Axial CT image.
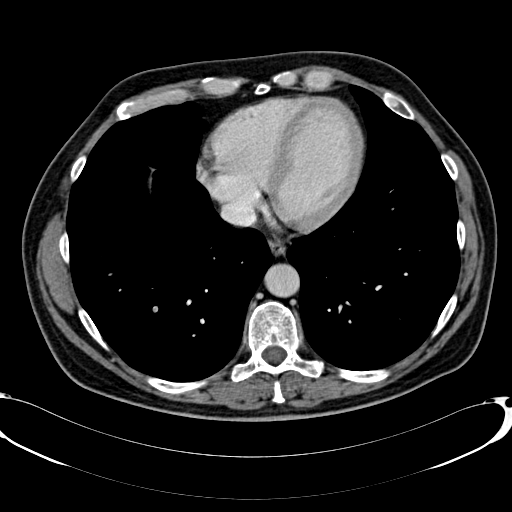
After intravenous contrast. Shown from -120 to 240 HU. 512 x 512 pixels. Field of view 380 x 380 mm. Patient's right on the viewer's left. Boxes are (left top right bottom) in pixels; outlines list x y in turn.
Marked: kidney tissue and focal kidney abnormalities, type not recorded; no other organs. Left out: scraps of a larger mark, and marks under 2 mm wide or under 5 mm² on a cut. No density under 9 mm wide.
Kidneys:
The slice lies above the level of the kidneys, by about 5 cm; no kidney tissue is cut.